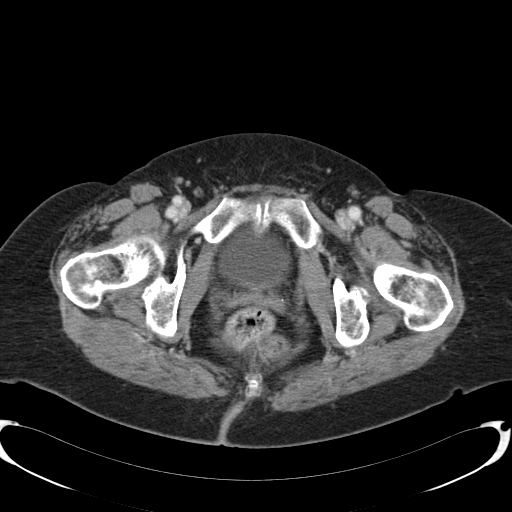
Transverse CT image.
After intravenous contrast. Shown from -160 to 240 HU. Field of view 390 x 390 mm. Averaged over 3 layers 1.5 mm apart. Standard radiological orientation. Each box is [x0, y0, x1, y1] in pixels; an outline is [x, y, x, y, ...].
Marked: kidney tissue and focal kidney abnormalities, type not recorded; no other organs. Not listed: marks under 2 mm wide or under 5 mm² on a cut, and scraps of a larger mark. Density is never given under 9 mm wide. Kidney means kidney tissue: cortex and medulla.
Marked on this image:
The slice lies below the level of the kidney, by roughly 18 cm; no kidney tissue is cut.